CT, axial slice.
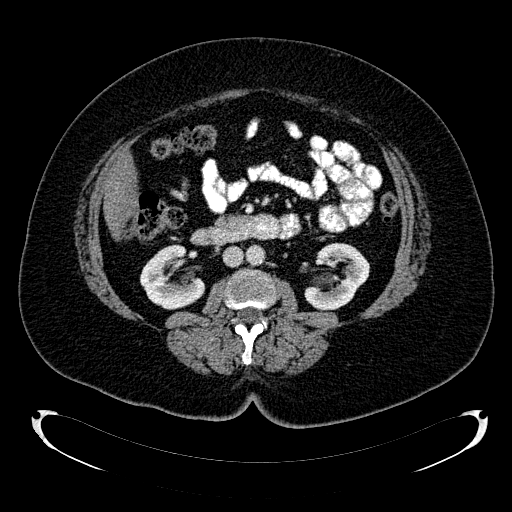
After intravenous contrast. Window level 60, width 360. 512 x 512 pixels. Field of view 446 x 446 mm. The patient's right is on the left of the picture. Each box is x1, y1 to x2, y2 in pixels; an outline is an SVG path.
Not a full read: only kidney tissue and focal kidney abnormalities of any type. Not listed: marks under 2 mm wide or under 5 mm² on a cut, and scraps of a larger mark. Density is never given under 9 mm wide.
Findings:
The right renal parenchyma is at x1=139 y1=244 x2=205 y2=311; the slice crosses its interpolar region. Left kidney tissue: outline M333 243H344L358 250L369 263V277L367 278L364 284L358 288L354 297L347 304L335 310H321L313 307L308 302L307 298L305 297V290L310 287H316L319 289L320 292L327 293L330 292L333 288L337 287L341 283V281L345 279L347 276L346 270L348 264L346 262H336L333 258H318V253L321 249Z, cut through its interpolar region.
Area marked in the left renal sinus, at x1=314 y1=270 x2=335 y2=287; lesion or part of the collecting system, not told apart; about 0 HU inside, hypodense to the adjacent parenchyma (105 HU).